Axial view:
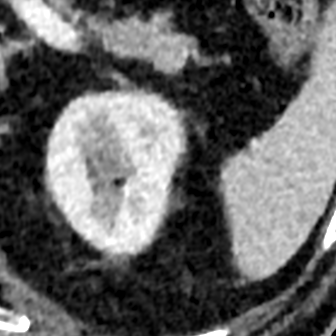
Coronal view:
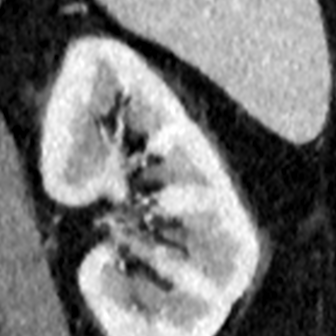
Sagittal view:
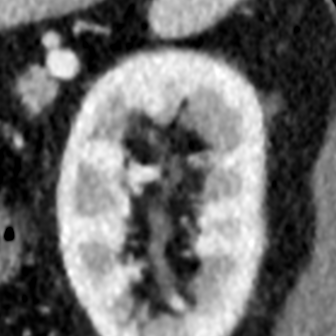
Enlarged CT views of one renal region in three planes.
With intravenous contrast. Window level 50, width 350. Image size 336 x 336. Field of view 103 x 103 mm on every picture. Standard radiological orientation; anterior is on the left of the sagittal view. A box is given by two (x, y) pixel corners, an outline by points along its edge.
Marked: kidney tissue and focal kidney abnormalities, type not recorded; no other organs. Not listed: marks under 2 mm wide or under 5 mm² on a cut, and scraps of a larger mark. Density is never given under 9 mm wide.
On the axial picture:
Left kidney tissue: (42, 86)-(189, 259); the slice crosses its upper pole.
No focal abnormality is marked in the left kidney on this image.
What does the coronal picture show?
The left renal parenchyma is at (38, 32)-(263, 335) (cut off by the picture's edge).
No focal abnormality is marked in the left kidney on this image.
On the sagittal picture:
Left kidney tissue: (51, 46)-(269, 335) (partly outside the picture).
The left kidney shows no marked lesion here.